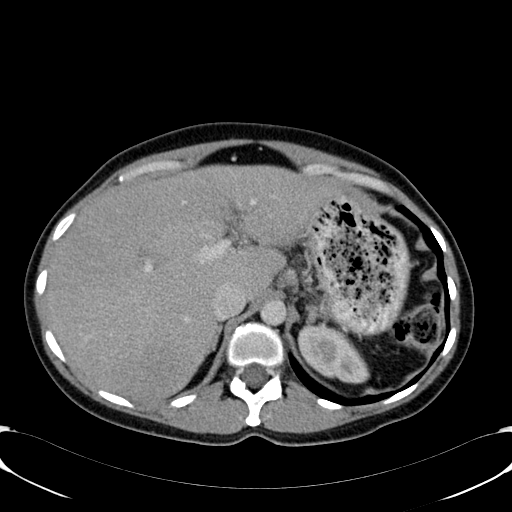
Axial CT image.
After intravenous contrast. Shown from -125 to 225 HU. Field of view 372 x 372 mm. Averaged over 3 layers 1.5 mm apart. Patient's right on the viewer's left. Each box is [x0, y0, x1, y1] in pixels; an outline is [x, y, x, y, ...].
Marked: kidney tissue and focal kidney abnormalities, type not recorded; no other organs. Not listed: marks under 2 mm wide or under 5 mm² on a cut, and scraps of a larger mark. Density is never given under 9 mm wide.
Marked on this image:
The right kidney is not seen on this cut. Left kidney tissue: outline [306, 326, 328, 327, 337, 330, 345, 336, 353, 344, 368, 366, 370, 374, 368, 380, 361, 384, 346, 384, 336, 378, 320, 374, 307, 364, 299, 351, 299, 334, 301, 330], cut through its upper pole.
No focal abnormality is marked in the left kidney on this image.